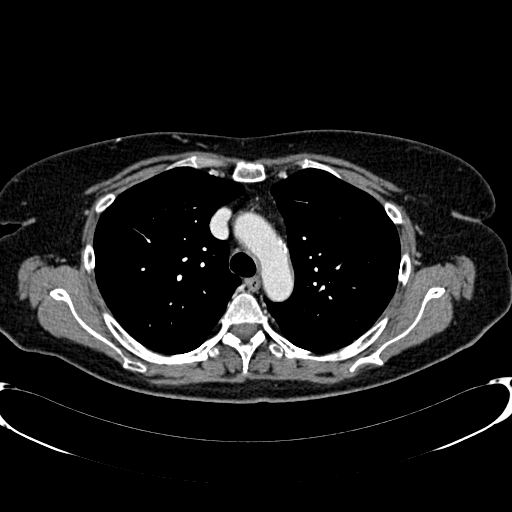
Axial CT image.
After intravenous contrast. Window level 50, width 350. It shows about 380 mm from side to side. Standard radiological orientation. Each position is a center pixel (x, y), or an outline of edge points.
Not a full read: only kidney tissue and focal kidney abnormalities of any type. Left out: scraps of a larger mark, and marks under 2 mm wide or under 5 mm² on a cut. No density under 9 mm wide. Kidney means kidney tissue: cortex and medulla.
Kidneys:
This slice is roughly 20 cm above the level of the kidney and shows no kidney.